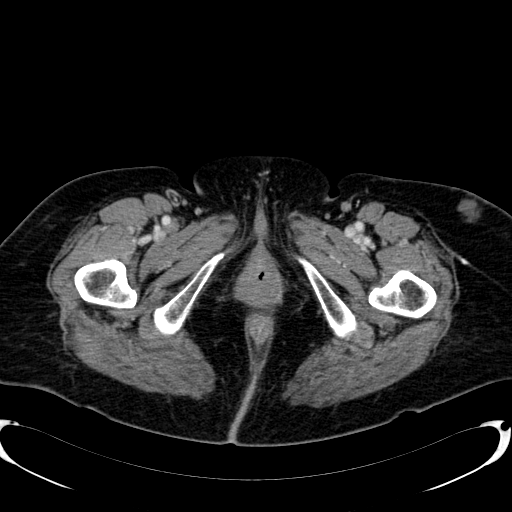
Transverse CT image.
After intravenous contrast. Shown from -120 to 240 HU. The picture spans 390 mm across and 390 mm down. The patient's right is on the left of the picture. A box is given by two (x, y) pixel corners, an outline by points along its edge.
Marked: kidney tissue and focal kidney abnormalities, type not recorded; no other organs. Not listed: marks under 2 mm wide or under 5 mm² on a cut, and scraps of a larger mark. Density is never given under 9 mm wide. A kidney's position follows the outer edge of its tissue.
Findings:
This slice is roughly 22 cm below the level of the kidney and shows no kidney.